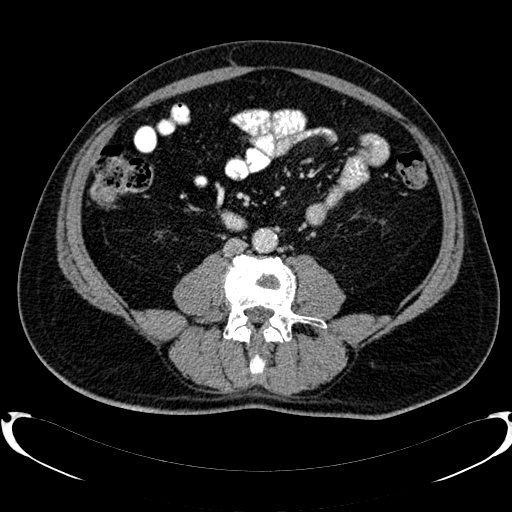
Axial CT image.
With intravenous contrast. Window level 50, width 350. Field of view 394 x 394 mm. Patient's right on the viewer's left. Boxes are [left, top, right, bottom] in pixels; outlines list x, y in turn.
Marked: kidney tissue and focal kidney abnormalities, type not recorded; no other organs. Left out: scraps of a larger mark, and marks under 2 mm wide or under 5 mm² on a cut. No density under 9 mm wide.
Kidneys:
The slice lies below the level of the kidneys, by less than 3 cm; no kidney tissue is cut.